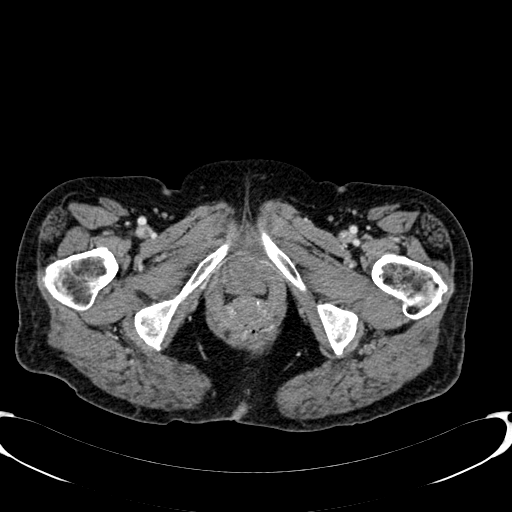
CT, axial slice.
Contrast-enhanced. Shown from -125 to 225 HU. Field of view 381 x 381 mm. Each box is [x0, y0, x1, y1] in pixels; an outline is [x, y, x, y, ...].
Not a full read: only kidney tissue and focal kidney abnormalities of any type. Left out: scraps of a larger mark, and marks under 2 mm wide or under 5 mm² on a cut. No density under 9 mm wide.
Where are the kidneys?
The slice lies below the level of the kidney, by about 17 cm; no kidney tissue is cut.
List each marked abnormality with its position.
None.